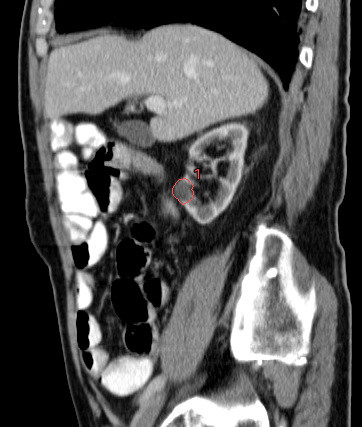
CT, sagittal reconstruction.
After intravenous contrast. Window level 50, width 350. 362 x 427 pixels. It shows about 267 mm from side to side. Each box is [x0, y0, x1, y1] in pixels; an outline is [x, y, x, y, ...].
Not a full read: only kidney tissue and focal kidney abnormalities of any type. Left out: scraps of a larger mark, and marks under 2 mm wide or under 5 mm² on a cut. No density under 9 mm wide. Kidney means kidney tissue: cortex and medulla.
Right kidney tissue: outline [228, 123, 241, 123, 248, 130, 247, 146, 245, 149, 245, 168, 243, 170, 241, 178, 229, 206, 213, 221, 201, 225, 195, 221, 184, 205, 184, 202, 191, 197, 192, 192, 190, 190, 192, 186, 190, 183, 183, 179, 186, 174, 190, 174, 192, 177, 192, 184, 194, 186, 197, 201, 201, 205, 208, 205, 214, 193, 220, 186, 226, 175, 232, 151, 232, 145, 230, 141, 226, 138, 217, 138, 209, 143, 212, 146, 204, 147, 200, 154, 198, 155, 191, 155, 191, 147, 195, 141, 206, 132].
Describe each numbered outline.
1. 17 x 13 mm focal lesion of the right kidney, anterior lower pole, mean about 10 HU, lower than the kidney tissue beside it (about 50 HU).